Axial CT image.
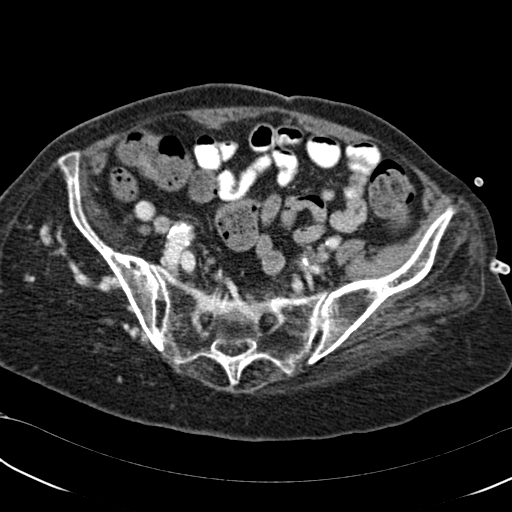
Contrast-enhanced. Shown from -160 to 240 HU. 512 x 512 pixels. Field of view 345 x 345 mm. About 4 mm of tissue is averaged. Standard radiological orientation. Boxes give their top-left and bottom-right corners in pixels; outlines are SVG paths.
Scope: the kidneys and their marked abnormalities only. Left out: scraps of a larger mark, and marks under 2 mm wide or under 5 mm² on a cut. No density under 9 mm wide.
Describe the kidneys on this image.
This slice is roughly 11 cm below the level of the kidney and shows no kidney.